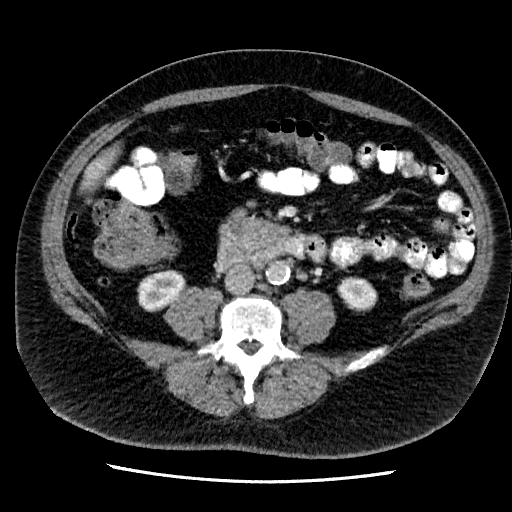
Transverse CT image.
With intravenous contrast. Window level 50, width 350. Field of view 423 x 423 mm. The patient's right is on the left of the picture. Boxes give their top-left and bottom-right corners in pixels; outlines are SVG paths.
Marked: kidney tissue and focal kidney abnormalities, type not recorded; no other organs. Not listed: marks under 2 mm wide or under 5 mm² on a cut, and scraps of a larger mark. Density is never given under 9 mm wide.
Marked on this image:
Right kidney x1=136 y1=269 x2=186 y2=313; the slice crosses its lower third. Left kidney tissue: x1=337 y1=276 x2=380 y2=313, at the level of its lower third.
No abnormality is recorded in either kidney on this cut.